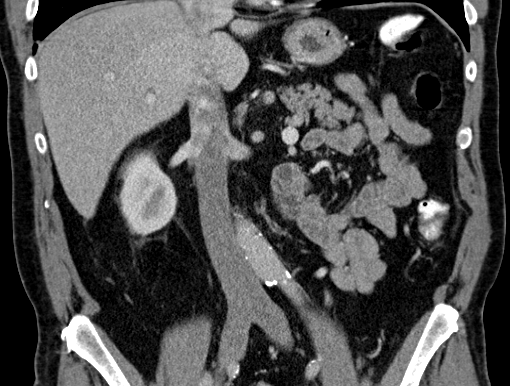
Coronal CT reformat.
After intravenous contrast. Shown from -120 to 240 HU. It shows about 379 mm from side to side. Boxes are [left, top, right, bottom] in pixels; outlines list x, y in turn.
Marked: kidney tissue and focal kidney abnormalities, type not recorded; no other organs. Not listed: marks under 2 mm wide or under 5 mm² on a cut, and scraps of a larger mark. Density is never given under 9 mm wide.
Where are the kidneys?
Right kidney [117, 151, 179, 238]. The left kidney is not seen on this cut.
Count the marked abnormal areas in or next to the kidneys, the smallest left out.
None.
The right kidney shows no marked focal lesion here.